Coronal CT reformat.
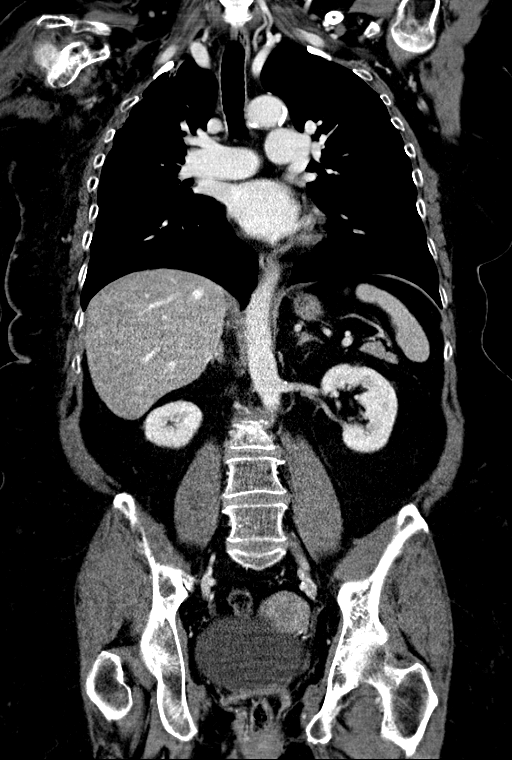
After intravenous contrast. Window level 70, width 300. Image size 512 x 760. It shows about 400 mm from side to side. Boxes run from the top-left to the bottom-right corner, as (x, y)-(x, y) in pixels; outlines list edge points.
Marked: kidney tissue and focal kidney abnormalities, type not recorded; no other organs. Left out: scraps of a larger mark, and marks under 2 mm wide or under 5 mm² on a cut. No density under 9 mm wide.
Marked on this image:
Right kidney tissue: (144, 397)-(203, 450). Left kidney tissue: (319, 362)-(399, 454).
No focal abnormality is marked in the right kidney on this image.